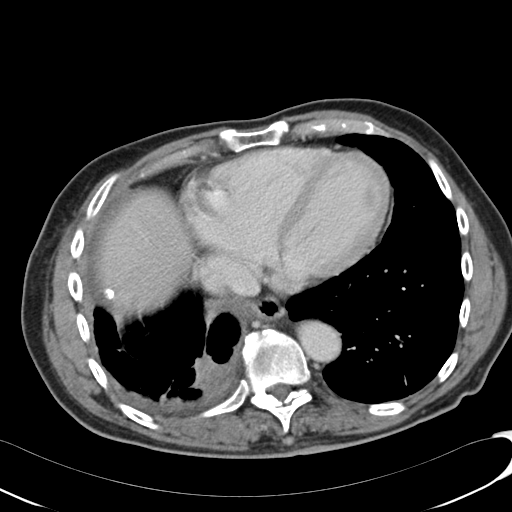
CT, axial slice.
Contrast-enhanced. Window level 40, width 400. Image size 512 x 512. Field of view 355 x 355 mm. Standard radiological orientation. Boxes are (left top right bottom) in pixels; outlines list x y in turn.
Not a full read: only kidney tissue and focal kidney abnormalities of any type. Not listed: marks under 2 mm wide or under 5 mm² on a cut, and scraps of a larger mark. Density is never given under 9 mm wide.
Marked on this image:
This slice is roughly 7 cm above the level of the kidneys and shows no kidney.